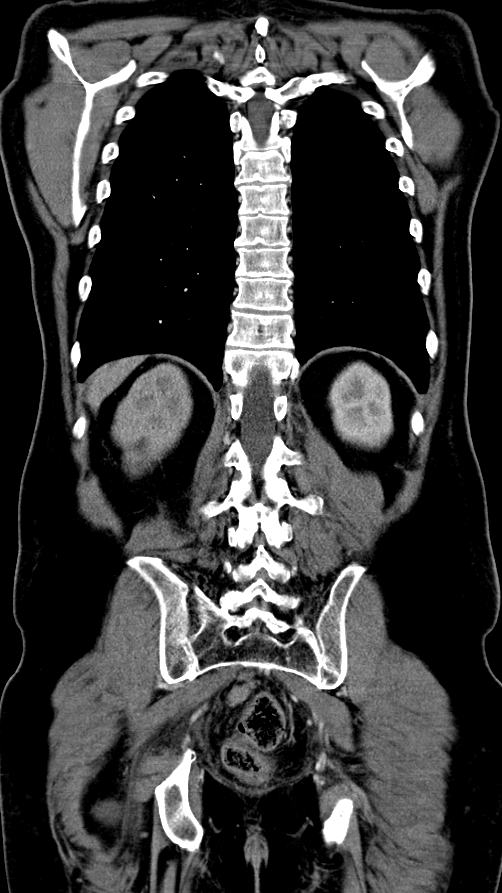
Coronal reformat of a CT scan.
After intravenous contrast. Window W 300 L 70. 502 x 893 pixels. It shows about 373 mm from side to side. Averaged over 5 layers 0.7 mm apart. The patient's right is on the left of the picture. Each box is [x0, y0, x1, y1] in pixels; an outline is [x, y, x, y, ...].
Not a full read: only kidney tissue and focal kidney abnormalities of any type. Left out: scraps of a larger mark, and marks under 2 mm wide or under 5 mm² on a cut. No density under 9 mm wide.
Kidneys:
Right kidney [110, 362, 195, 476]. Left kidney tissue: [328, 360, 395, 449].
No focal abnormality is recorded in either kidney on this cut.